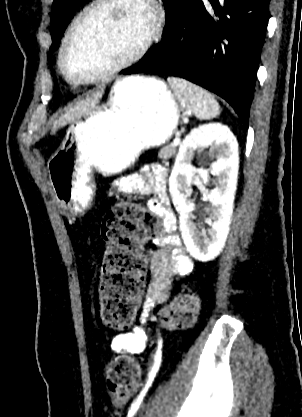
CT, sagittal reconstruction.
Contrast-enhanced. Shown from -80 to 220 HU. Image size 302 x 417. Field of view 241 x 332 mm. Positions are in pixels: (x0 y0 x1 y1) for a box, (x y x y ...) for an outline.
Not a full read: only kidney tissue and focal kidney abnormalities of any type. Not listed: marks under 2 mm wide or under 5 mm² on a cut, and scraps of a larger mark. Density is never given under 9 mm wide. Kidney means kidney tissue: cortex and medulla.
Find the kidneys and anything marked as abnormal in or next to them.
The left renal parenchyma is at (167 121 241 264).
The left kidney shows no marked abnormality here.